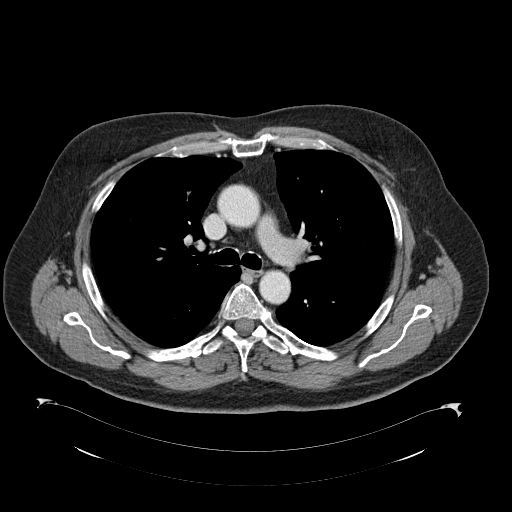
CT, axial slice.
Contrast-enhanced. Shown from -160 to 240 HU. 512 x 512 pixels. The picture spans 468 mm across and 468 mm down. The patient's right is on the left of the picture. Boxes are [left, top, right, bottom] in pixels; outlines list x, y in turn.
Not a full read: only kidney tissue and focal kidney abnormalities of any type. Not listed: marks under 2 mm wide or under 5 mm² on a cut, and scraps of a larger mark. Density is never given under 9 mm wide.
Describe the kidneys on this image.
This slice is about 17 cm above the level of the kidneys and shows no kidney.